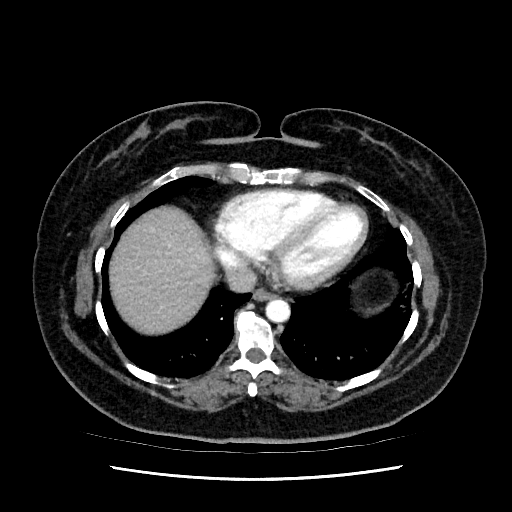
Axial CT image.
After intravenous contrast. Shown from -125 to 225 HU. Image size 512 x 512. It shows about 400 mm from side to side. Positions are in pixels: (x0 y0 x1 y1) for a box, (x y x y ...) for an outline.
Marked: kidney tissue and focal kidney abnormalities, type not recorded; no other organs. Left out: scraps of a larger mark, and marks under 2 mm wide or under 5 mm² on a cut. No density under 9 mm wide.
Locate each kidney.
No kidney is on this slice, which lies about 6 cm above the level of the kidneys.
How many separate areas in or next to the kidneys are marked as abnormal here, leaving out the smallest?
None.